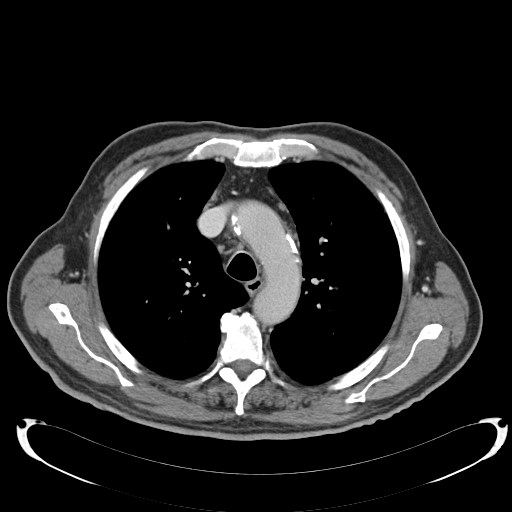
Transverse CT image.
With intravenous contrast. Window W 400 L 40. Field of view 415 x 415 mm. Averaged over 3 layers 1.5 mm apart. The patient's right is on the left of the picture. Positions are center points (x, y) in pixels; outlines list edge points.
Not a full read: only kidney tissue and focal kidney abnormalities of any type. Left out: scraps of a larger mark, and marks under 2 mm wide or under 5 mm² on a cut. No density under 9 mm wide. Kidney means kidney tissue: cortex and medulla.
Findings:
This slice is about 23 cm above the level of the kidneys and shows no kidney.